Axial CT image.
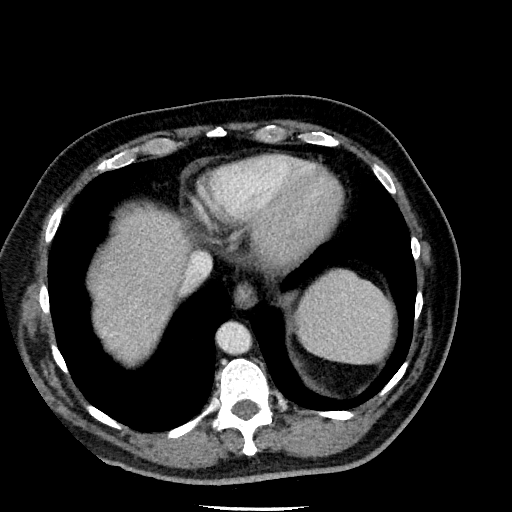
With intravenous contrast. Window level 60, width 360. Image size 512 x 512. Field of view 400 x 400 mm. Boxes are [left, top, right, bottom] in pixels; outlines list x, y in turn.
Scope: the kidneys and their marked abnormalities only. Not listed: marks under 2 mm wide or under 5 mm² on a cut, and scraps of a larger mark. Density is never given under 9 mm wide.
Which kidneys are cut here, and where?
The slice lies above the level of the kidney, by about 3 cm; no kidney tissue is cut.
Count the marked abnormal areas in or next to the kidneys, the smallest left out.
None.